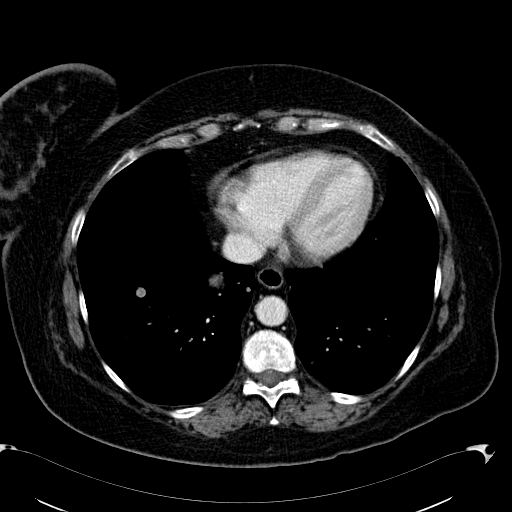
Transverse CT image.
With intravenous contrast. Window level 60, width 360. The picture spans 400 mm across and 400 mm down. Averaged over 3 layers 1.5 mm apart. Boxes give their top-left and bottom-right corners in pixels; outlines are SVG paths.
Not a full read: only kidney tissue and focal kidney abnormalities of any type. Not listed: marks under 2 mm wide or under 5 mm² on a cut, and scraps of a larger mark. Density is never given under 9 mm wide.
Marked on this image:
This slice is about 5 cm above the level of the kidneys and shows no kidney.